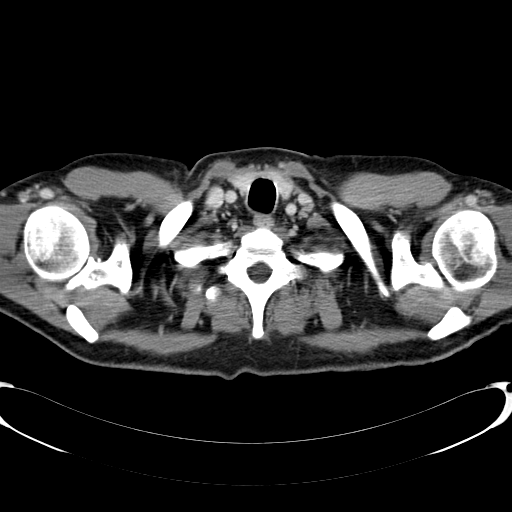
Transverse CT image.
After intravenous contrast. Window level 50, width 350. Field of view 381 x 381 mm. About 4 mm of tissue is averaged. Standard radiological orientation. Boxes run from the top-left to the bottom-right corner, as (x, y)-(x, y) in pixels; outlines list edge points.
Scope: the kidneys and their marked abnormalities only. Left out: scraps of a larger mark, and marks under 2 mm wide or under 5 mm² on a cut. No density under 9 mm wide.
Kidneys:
This slice is about 24 cm above the level of the kidneys and shows no kidney.